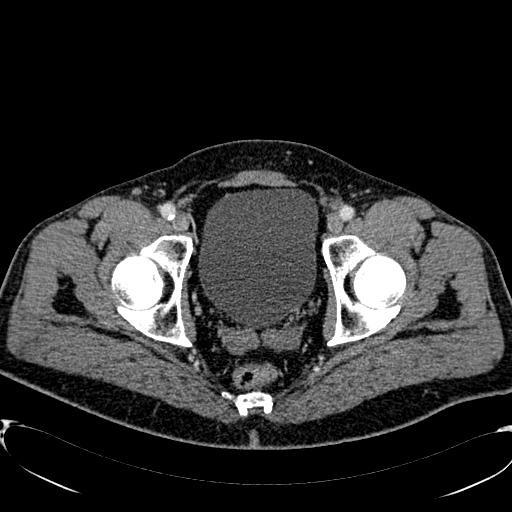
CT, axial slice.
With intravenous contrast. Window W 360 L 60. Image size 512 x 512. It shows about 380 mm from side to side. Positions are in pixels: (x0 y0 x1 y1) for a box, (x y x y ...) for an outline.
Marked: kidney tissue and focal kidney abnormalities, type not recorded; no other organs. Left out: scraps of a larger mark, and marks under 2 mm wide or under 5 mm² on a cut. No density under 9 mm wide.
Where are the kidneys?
No kidney is on this slice, which lies roughly 17 cm below the level of the kidney.
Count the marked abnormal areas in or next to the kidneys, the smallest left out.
None.